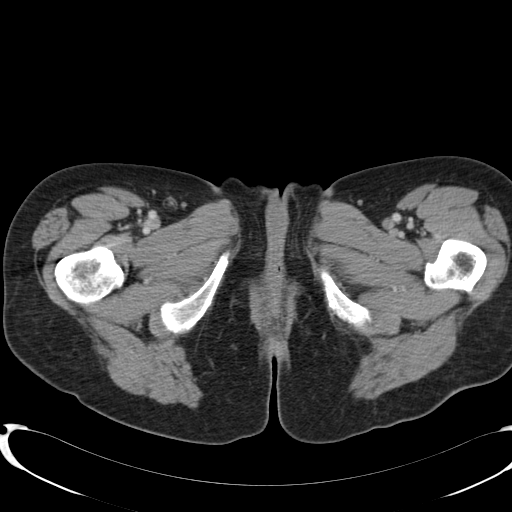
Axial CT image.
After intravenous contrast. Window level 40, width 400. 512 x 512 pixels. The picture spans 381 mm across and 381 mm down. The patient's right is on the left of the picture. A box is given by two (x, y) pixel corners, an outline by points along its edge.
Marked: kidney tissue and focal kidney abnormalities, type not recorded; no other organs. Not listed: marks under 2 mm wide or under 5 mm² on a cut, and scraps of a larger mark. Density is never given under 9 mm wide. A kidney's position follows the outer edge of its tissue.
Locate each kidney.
No kidney is on this slice, which lies roughly 22 cm below the level of the kidneys.
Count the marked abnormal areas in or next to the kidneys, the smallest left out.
None.